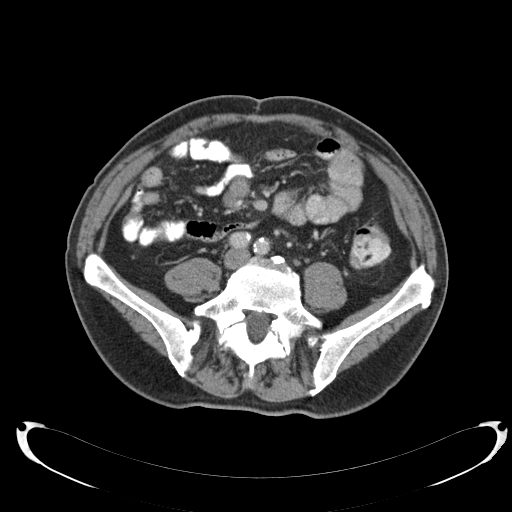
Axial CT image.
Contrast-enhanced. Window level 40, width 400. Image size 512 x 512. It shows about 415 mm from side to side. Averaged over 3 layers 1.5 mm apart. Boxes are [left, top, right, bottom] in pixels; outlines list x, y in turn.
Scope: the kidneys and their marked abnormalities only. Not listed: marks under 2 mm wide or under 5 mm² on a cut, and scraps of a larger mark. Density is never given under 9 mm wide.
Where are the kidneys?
The slice lies below the level of the kidneys, by about 3 cm; no kidney tissue is cut.
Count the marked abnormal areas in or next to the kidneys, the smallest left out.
None.